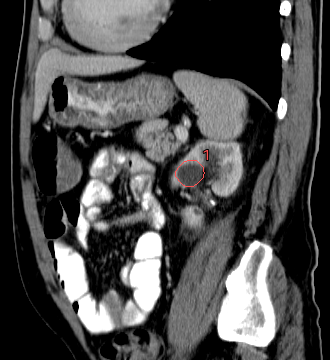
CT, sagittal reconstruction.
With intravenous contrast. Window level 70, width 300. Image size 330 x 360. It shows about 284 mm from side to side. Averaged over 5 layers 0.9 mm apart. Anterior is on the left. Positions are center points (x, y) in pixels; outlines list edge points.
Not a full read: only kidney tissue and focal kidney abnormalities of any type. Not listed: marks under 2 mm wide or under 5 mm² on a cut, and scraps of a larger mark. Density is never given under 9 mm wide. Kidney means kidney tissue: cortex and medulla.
Left kidney tissue: in two parts, outline (201, 140) (234, 141) (242, 149) (242, 178) (238, 188) (227, 197) (216, 195) (212, 188) (212, 181) (217, 177) (217, 170) (220, 167) (217, 164) (207, 164) (204, 167) (201, 167) (196, 162) (185, 163) (177, 172) (177, 175) (183, 185) (174, 186) (171, 184) (169, 176) (174, 170) (173, 168) (187, 155) (190, 148) and outline (191, 205) (198, 208) (196, 211) (196, 212) (198, 214) (202, 212) (204, 216) (203, 217) (203, 222) (200, 225) (198, 225) (196, 228) (190, 226) (187, 222) (185, 216) (181, 213) (183, 207).
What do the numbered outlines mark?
1. The left kidney has a focal lesion of 22 mm, anterior interpolar region, attenuation near 5 HU, near water density.
Marked but not outlined on the picture:
Left renal focal lesion, at center (190, 222); seen only at its margin on this cut.
Focal lesion of the left kidney, at center (211, 154); only its edge is cut here.